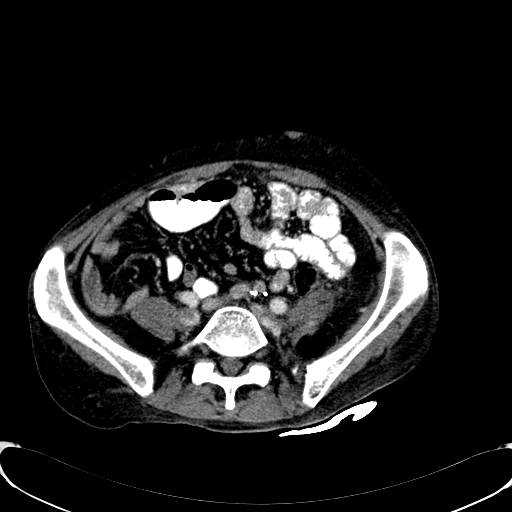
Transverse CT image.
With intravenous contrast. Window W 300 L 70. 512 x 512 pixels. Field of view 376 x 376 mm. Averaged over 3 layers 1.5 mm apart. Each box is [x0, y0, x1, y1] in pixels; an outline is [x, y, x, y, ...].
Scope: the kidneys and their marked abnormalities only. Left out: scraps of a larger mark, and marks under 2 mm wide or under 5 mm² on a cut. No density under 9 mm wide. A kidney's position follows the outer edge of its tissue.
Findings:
This slice is roughly 6 cm below the level of the kidneys and shows no kidney.